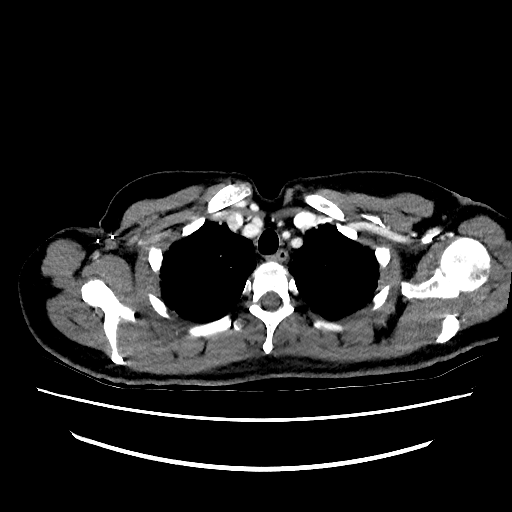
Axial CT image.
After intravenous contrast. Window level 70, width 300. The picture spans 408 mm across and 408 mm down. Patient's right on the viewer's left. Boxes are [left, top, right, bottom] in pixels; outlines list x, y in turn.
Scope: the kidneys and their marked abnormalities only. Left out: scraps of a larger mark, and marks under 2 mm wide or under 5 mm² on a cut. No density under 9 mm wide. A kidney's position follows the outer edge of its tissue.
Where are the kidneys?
This slice is about 24 cm above the level of the kidneys and shows no kidney.
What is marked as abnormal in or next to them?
None.